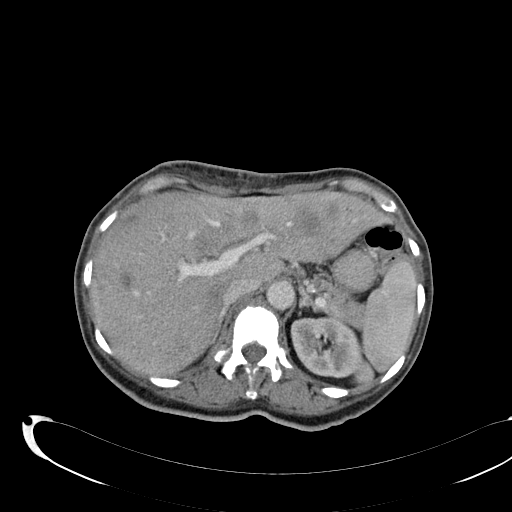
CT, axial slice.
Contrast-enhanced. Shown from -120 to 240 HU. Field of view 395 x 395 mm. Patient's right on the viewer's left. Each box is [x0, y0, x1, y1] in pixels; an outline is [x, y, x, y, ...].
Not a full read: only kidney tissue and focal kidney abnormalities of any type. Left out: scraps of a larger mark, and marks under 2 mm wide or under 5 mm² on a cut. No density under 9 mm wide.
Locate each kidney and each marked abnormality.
No right kidney on this image. Left kidney [290, 316, 361, 379], at the level of its upper pole.
No focal abnormality is recorded in the left kidney on this cut.